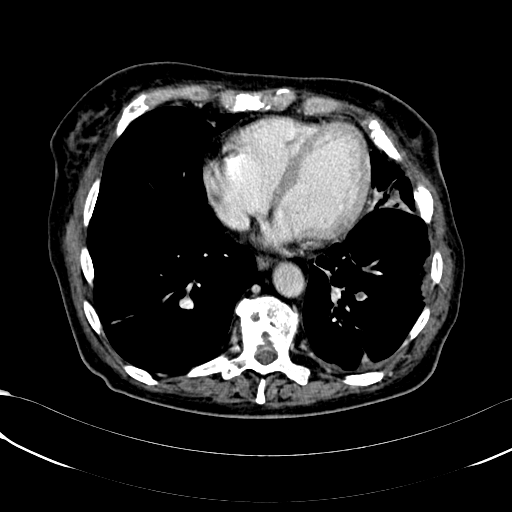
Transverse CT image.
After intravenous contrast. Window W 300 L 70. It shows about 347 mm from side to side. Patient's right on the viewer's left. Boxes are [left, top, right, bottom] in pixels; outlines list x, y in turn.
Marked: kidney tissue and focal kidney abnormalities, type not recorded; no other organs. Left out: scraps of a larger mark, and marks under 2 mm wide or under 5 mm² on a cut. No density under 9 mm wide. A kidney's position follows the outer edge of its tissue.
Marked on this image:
This slice is roughly 6 cm above the level of the kidneys and shows no kidney.